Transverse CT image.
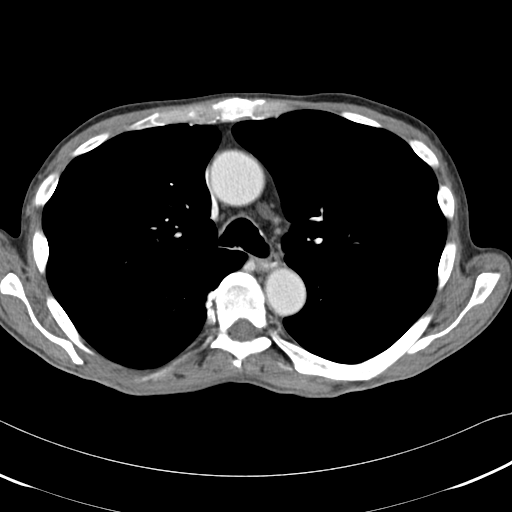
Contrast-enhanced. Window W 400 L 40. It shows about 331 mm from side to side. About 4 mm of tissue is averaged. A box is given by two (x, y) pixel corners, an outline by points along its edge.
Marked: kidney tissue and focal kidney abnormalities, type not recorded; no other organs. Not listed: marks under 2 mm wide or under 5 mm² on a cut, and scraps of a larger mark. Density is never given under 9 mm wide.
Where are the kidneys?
No kidney is on this slice, which lies roughly 14 cm above the level of the kidneys.
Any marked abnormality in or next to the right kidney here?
No.
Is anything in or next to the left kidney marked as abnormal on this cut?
No.